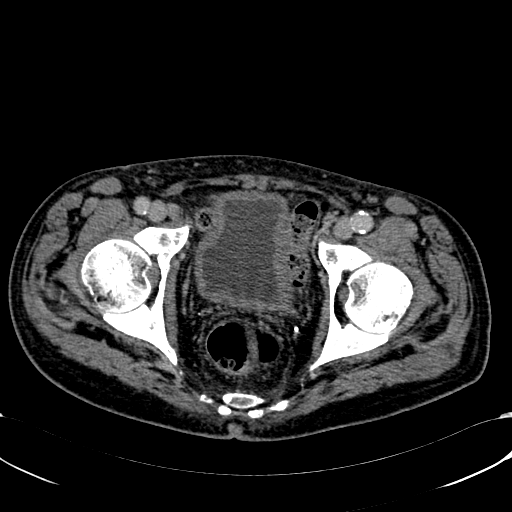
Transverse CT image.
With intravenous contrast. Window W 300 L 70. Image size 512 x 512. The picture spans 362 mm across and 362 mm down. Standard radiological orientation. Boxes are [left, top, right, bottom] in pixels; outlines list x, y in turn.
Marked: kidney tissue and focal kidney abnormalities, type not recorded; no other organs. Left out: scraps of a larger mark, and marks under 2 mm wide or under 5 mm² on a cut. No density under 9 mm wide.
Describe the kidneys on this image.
This slice is about 15 cm below the level of the kidneys and shows no kidney.